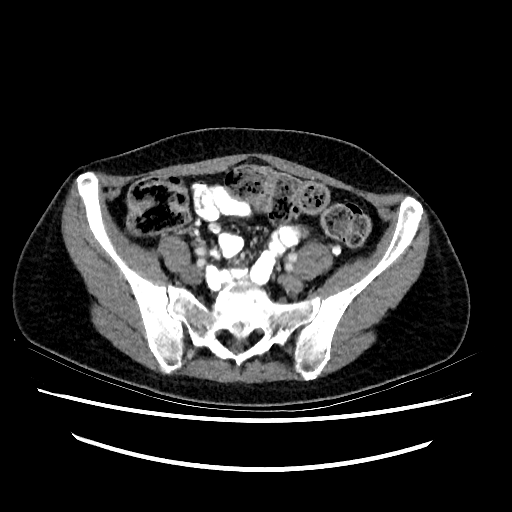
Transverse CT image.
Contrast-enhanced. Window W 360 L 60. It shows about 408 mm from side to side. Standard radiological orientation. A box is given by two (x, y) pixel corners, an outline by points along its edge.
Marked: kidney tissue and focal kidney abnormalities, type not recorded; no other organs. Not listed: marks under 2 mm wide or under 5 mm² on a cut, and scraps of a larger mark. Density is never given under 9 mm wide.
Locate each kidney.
This slice is roughly 9 cm below the level of the kidneys and shows no kidney.
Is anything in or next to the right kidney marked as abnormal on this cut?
No.
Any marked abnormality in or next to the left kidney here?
No.